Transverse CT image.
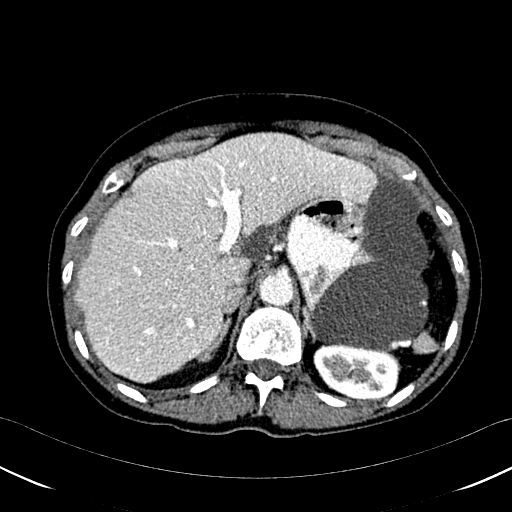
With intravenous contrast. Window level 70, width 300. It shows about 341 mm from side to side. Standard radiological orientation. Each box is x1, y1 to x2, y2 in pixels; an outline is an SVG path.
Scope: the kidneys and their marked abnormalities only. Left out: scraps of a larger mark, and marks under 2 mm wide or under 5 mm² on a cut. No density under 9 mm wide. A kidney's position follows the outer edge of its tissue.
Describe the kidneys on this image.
The right kidney ends at about this level. The left renal parenchyma is at x1=312 y1=344 x2=400 y2=401, cut through its upper third.
The left kidney shows no marked focal lesion here.